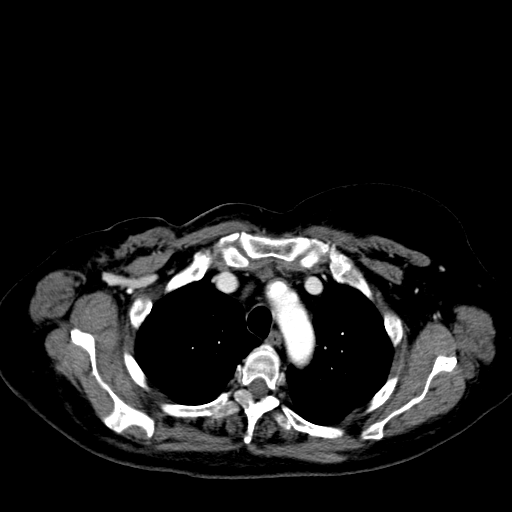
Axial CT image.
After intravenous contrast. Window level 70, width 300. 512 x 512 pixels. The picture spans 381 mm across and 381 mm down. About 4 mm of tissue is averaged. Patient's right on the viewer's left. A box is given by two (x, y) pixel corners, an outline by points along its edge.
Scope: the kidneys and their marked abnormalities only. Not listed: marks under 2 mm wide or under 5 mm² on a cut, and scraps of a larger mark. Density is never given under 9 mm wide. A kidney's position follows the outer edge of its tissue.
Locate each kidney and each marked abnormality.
This slice is roughly 17 cm above the level of the kidneys and shows no kidney.